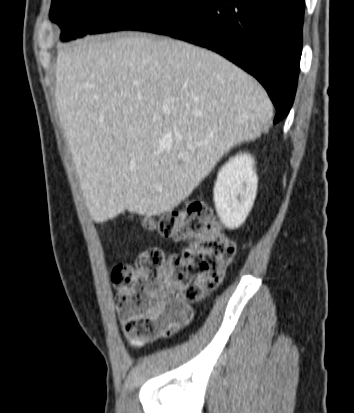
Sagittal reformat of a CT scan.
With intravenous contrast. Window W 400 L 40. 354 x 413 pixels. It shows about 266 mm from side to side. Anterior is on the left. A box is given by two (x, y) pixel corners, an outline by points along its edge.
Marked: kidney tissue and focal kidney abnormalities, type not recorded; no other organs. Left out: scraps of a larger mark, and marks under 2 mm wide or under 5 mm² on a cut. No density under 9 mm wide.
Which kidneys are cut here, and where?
Right kidney tissue: (211, 154)-(259, 229).
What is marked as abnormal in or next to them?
No abnormality is recorded in the right kidney on this cut.